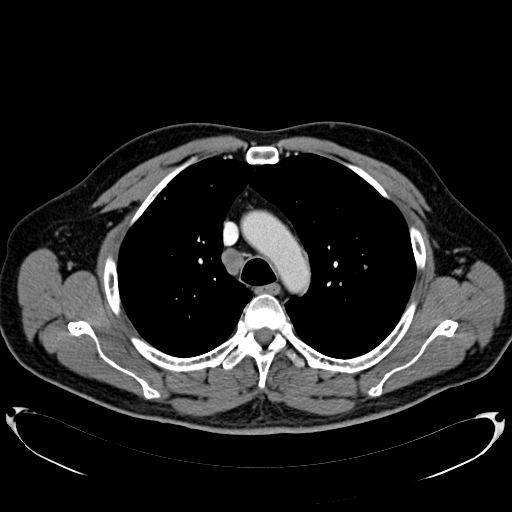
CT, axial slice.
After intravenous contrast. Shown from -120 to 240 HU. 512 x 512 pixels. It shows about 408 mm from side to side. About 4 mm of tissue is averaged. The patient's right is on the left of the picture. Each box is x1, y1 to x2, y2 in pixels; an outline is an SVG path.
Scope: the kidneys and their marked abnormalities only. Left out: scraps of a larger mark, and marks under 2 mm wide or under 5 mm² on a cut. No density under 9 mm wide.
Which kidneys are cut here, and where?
The slice lies above the level of the kidneys, by roughly 23 cm; no kidney tissue is cut.
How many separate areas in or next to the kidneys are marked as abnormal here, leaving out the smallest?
None.